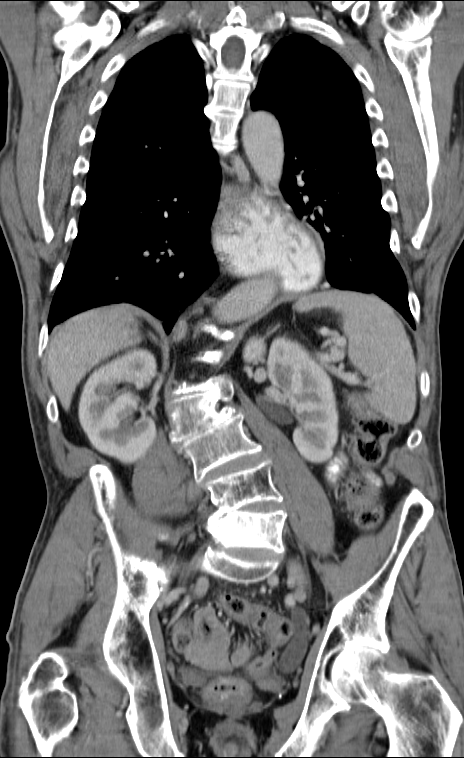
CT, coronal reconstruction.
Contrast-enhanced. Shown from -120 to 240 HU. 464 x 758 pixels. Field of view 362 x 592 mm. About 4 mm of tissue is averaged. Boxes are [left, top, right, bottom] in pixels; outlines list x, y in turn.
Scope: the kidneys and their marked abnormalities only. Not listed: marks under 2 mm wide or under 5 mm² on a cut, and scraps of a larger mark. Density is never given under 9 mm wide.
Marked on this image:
Right kidney [77, 349, 158, 466]. Left kidney tissue: in two parts, outline [251, 340, 261, 340, 265, 344, 266, 351, 263, 356, 263, 359, 249, 360, 245, 358, 244, 350, 246, 348, 247, 344] and outline [275, 338, 291, 340, 305, 348, 312, 358, 326, 372, 332, 383, 338, 411, 338, 441, 333, 449, 330, 458, 322, 464, 312, 464, 299, 453, 293, 441, 294, 431, 299, 425, 294, 409, 290, 405, 289, 400, 284, 396, 283, 393, 278, 388, 271, 385, 268, 377, 267, 356, 272, 342].
No focal abnormality is marked in either kidney on this image.